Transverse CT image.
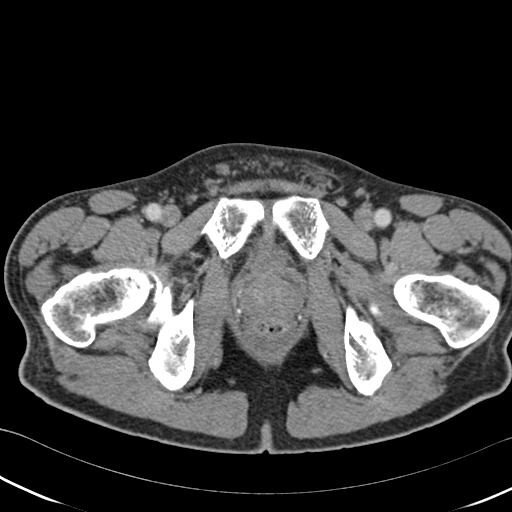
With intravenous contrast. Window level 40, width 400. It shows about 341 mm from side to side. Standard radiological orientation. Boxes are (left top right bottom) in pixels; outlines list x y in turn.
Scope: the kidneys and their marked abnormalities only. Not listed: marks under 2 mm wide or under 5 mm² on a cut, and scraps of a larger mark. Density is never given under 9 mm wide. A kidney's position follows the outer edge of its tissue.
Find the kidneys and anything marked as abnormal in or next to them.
The slice lies below the level of the kidneys, by about 21 cm; no kidney tissue is cut.